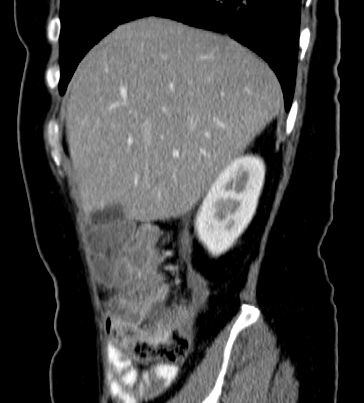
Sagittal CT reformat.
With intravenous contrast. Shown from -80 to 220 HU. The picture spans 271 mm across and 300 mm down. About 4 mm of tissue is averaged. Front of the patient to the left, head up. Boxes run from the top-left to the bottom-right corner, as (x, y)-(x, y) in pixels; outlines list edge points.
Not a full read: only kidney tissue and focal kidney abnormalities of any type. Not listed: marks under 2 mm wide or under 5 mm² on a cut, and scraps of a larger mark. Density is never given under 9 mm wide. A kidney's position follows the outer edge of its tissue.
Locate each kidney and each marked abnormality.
Right kidney tissue: (194, 153)-(267, 257).
No focal abnormality is marked in the right kidney on this image.